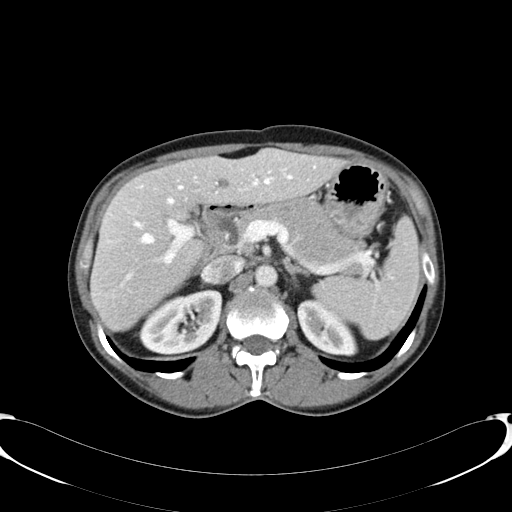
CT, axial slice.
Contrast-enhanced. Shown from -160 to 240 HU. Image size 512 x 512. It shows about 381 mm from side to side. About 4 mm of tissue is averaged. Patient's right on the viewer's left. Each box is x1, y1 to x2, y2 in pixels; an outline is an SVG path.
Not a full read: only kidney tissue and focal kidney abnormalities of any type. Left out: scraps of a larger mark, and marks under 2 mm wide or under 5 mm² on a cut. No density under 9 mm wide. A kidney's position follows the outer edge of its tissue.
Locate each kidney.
Right kidney tissue: outline M207 290L218 291L221 294L222 306L220 311L219 323L216 326L214 333L206 343L196 348L194 351L182 352L172 355L159 354L145 347L141 340V331L146 320L152 313H154L157 309L166 304L167 302L174 300L175 298L187 297L191 294Z. Left kidney tissue: outline M305 301L320 302L330 312L339 317L347 325L356 344V352L353 355H333L332 353L325 352L322 349L317 348L312 343H310L308 338L302 332L298 317V308L300 307L302 302Z, cut through its upper pole.
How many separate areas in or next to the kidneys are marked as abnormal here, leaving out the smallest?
None.
No focal abnormality is marked in either kidney on this image.